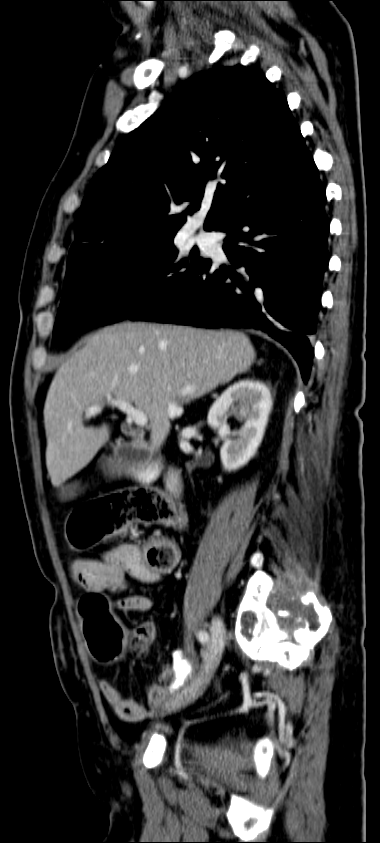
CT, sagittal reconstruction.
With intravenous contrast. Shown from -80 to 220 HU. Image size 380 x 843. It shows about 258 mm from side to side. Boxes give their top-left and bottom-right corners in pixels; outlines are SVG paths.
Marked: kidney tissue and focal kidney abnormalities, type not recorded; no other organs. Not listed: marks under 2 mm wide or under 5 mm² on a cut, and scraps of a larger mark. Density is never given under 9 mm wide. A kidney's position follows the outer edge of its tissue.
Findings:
Right kidney x1=206 y1=376 x2=273 y2=473.
No focal abnormality is marked in the right kidney on this image.